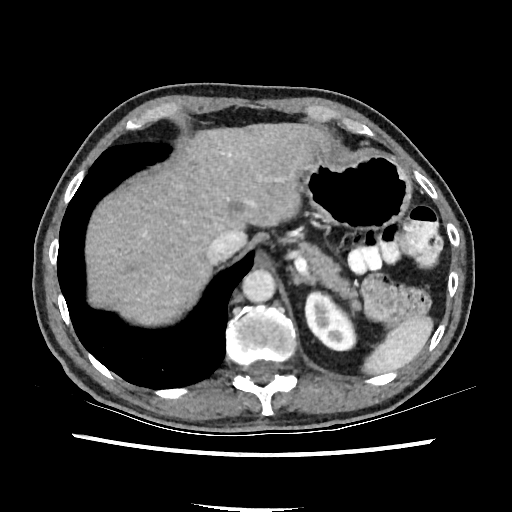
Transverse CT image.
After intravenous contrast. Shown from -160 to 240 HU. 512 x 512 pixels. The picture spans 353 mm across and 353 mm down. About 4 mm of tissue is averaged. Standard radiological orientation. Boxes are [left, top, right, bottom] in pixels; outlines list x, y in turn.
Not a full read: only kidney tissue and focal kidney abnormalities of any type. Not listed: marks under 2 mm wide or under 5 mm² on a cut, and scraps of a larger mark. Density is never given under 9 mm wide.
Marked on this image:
The right kidney is not seen on this cut. Left kidney tissue: [304, 290, 357, 353]; the slice crosses its upper pole.
| Finding | Site and notes | Size | Density | Location |
|---|---|---|---|---|
| focal abnormality, left kidney | under 5 mm on this cut | - | - | [320, 290, 328, 296] |